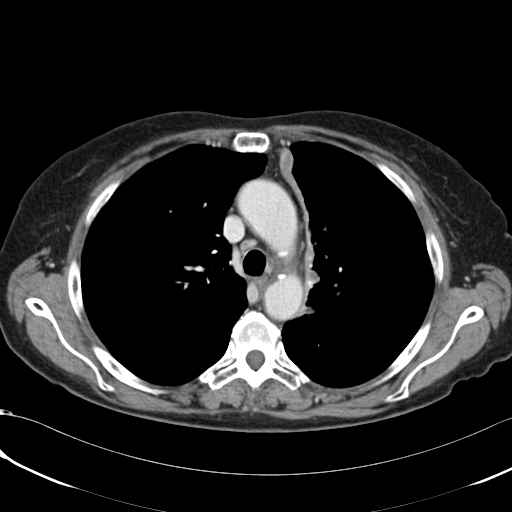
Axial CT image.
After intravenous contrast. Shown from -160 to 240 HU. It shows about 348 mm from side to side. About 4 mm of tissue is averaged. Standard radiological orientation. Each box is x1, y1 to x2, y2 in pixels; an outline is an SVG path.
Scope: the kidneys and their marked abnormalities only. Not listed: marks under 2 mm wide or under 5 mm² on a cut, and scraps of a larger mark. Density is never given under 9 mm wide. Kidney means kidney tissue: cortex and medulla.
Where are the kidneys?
This slice is roughly 18 cm above the level of the kidneys and shows no kidney.
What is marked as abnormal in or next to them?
None.